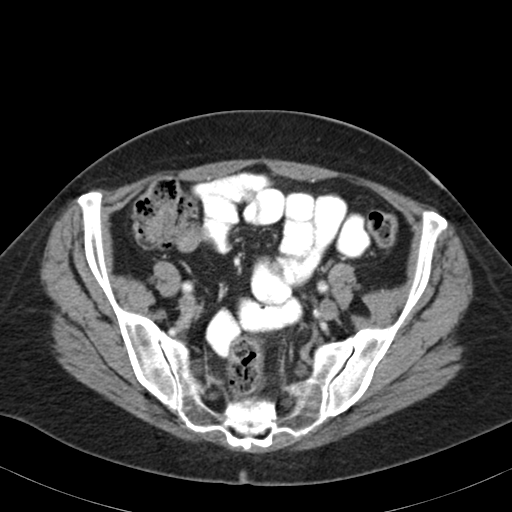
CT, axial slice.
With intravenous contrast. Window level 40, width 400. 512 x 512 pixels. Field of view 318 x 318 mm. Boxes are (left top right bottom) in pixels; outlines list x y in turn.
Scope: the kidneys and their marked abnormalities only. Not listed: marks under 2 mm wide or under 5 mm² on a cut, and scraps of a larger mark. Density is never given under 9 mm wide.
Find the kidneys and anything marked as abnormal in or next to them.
The slice lies below the level of the kidneys, by about 11 cm; no kidney tissue is cut.